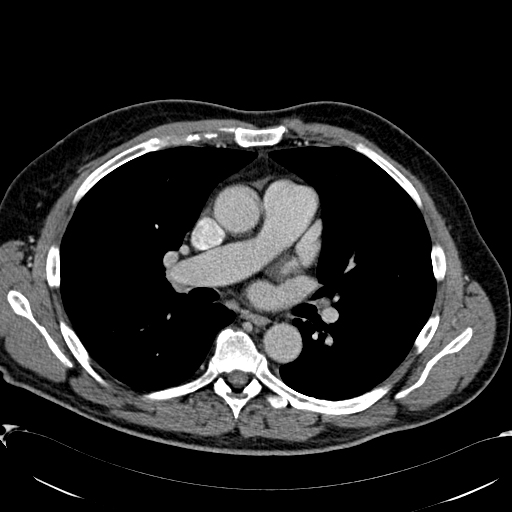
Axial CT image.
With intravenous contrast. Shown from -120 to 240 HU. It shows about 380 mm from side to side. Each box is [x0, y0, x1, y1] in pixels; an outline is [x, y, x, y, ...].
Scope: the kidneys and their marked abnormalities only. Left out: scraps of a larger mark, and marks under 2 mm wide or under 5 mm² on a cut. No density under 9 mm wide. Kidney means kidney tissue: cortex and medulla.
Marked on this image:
This slice is about 16 cm above the level of the kidney and shows no kidney.